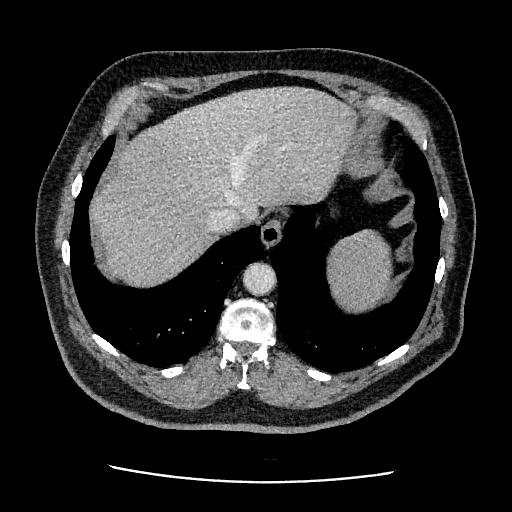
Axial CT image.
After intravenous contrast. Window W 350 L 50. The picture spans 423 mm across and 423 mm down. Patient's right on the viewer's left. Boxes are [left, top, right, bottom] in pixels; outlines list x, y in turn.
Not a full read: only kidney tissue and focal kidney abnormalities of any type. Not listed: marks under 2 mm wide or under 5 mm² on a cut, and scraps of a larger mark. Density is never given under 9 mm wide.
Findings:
The slice lies above the level of the kidneys, by roughly 4 cm; no kidney tissue is cut.